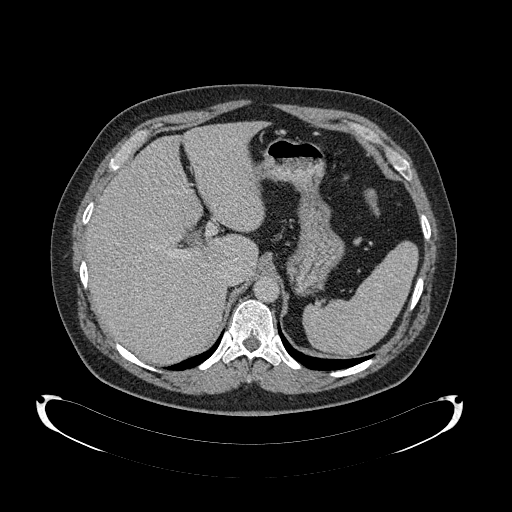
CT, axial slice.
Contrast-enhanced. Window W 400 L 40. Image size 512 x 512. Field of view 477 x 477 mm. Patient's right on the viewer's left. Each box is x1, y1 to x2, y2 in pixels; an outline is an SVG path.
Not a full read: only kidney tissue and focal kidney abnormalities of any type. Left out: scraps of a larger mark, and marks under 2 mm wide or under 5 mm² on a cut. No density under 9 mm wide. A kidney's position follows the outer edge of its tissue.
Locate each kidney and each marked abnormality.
This slice is less than 3 cm above the level of the kidneys and shows no kidney.